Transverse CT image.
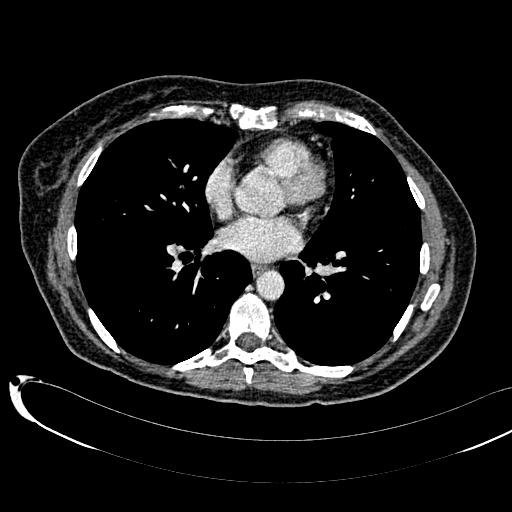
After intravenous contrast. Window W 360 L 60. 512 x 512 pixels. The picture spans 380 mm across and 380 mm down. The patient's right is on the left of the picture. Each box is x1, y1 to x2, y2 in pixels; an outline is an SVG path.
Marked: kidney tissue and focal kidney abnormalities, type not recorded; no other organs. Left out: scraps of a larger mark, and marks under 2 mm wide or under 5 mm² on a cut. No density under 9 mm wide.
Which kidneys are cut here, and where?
No kidney is on this slice, which lies about 10 cm above the level of the kidneys.
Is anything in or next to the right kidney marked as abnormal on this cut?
No.
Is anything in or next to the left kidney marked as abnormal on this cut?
No.